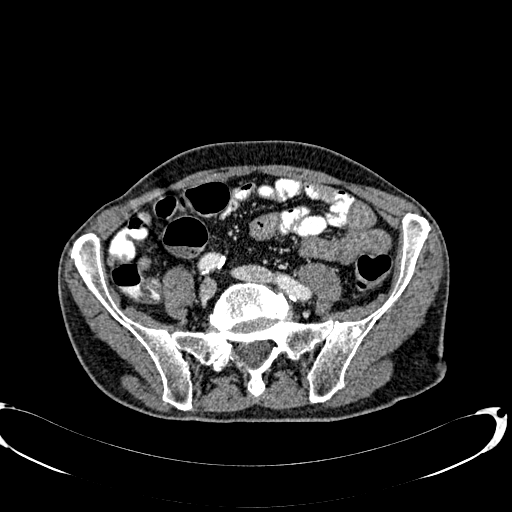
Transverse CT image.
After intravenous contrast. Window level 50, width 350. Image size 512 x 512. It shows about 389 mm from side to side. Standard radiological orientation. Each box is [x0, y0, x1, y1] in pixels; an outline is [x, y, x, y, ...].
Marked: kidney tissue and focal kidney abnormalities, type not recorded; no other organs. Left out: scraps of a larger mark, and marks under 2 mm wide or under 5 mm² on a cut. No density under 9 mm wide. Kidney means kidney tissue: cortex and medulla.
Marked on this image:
The slice lies below the level of the kidney, by about 6 cm; no kidney tissue is cut.